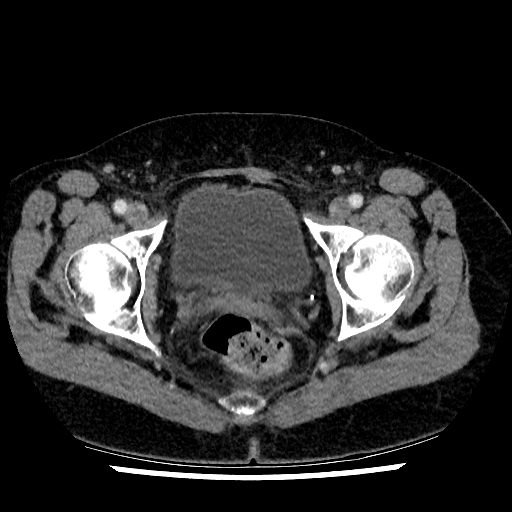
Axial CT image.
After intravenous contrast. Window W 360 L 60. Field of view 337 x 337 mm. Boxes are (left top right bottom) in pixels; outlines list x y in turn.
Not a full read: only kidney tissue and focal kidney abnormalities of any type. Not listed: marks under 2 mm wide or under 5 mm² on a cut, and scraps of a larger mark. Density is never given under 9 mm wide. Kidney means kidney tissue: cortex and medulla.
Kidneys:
The slice lies below the level of the kidneys, by roughly 17 cm; no kidney tissue is cut.